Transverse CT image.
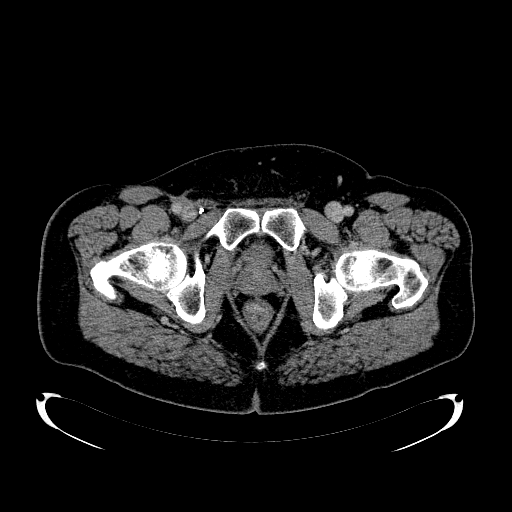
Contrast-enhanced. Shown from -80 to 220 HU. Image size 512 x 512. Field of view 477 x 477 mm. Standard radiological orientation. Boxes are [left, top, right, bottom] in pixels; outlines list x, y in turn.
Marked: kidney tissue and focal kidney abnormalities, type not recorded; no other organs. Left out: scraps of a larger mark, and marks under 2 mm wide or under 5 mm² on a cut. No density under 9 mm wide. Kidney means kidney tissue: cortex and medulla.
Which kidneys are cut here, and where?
The slice lies below the level of the kidneys, by about 22 cm; no kidney tissue is cut.
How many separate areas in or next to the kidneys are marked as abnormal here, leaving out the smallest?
None.